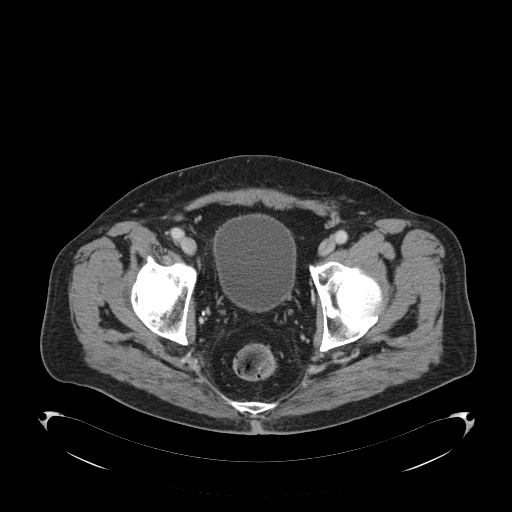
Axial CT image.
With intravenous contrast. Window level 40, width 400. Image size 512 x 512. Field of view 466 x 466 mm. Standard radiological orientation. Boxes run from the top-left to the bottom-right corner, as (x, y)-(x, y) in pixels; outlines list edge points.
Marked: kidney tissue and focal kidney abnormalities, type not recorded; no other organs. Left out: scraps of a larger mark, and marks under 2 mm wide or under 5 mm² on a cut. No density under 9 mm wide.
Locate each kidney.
No kidney is on this slice, which lies roughly 18 cm below the level of the kidneys.
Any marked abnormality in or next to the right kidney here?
No.
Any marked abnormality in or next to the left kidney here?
No.